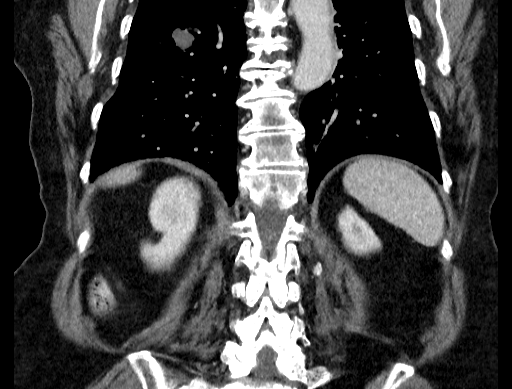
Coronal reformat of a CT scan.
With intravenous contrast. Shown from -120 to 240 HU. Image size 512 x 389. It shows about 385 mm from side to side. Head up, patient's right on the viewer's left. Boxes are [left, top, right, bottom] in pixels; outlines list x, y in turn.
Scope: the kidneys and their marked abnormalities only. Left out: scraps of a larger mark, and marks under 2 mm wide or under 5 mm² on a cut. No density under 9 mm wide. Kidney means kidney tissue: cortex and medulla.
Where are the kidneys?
Right kidney tissue: outline [174, 177, 190, 178, 198, 187, 199, 199, 197, 219, 195, 222, 196, 231, 187, 241, 186, 246, 181, 255, 174, 262, 170, 263, 169, 265, 153, 265, 148, 262, 143, 256, 143, 247, 147, 243, 147, 241, 150, 241, 153, 246, 157, 245, 160, 242, 161, 239, 151, 223, 149, 205, 154, 194, 164, 182, 167, 179]. Left kidney tissue: outline [347, 205, 350, 205, 365, 220, 377, 235, 381, 243, 379, 251, 370, 254, 354, 254, 347, 248, 342, 239, 342, 231, 338, 224, 340, 213].
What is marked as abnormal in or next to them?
No focal abnormality is recorded in either kidney on this cut.